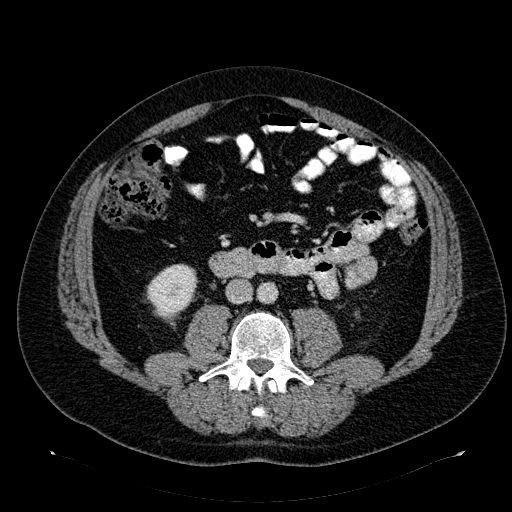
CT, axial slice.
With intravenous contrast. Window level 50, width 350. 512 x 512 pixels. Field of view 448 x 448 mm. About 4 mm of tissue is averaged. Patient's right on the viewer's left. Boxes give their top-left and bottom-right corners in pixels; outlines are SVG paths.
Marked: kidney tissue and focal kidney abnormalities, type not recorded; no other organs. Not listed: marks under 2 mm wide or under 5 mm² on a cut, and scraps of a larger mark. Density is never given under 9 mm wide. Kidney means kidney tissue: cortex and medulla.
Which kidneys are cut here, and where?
Right kidney tissue: x1=145 y1=263 x2=200 y2=319, cut through its lower pole. The left kidney is not seen on this cut.
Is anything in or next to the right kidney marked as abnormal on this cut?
None to list on this cut.
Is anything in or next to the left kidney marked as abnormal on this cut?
No.